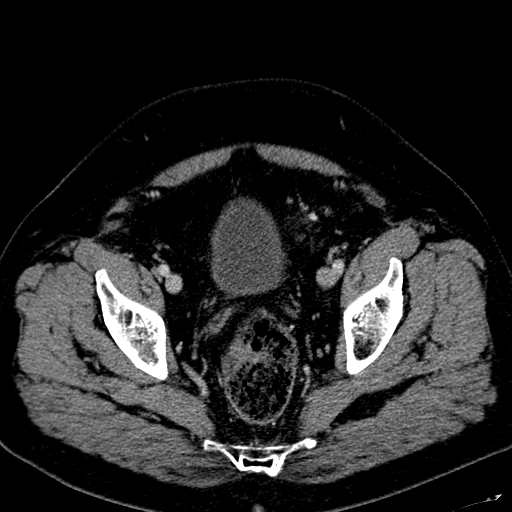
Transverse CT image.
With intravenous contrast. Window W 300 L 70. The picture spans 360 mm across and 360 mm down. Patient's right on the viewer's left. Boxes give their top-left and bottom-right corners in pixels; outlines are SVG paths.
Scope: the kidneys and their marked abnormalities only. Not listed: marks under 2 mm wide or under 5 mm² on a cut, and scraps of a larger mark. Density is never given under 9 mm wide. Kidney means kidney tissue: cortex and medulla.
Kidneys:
This slice is about 15 cm below the level of the kidneys and shows no kidney.